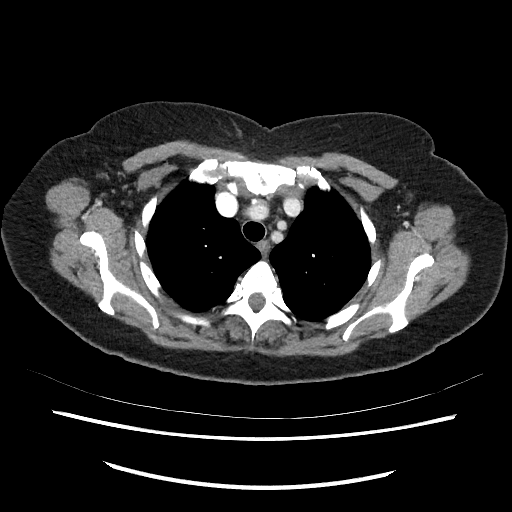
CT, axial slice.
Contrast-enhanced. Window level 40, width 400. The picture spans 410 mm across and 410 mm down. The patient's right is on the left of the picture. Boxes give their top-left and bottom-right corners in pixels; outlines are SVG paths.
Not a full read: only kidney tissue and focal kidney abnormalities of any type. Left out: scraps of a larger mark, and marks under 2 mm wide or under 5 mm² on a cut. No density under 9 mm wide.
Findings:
The slice lies above the level of the kidneys, by about 21 cm; no kidney tissue is cut.